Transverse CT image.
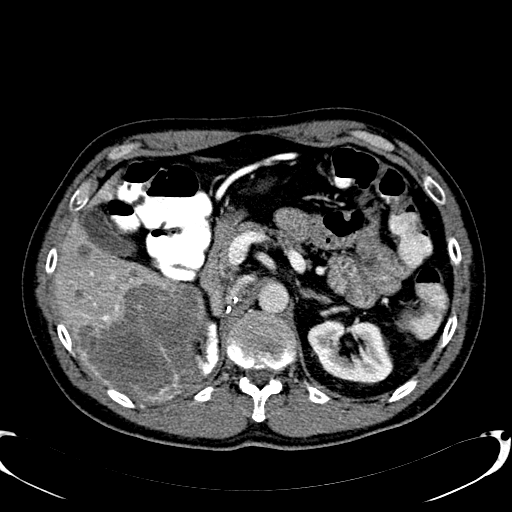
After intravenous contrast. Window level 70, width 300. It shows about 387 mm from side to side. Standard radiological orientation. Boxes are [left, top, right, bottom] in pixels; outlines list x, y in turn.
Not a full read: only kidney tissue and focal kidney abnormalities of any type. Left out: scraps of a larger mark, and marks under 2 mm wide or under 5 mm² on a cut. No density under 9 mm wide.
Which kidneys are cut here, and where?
The right renal fossa holds no kidney. The left renal parenchyma is at [306, 319, 394, 385].
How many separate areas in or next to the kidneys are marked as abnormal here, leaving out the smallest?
One.
Left renal lesion, at [328, 345, 338, 351]; only its edge is cut here.